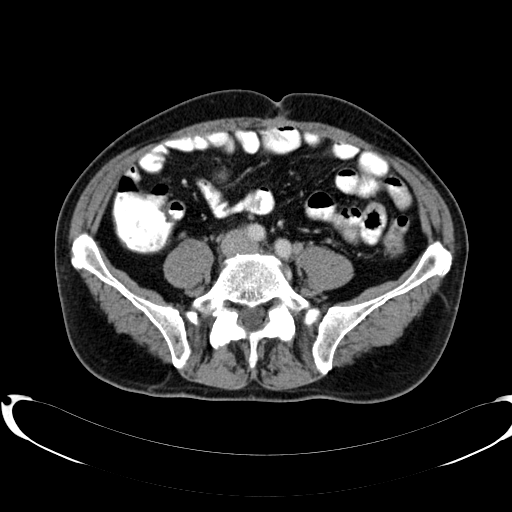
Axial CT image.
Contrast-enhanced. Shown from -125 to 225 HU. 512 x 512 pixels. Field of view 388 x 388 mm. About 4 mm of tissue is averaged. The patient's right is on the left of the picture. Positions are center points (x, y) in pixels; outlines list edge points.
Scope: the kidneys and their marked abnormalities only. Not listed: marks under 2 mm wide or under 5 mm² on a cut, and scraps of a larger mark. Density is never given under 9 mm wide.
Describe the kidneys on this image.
This slice is roughly 3 cm below the level of the kidneys and shows no kidney.